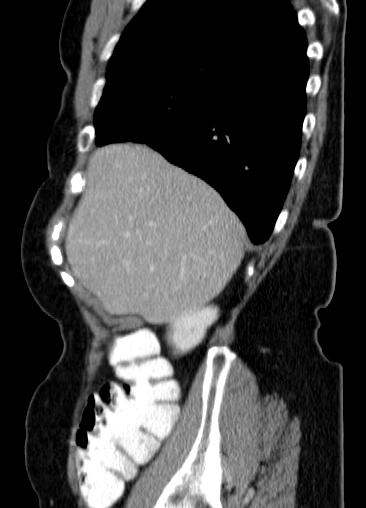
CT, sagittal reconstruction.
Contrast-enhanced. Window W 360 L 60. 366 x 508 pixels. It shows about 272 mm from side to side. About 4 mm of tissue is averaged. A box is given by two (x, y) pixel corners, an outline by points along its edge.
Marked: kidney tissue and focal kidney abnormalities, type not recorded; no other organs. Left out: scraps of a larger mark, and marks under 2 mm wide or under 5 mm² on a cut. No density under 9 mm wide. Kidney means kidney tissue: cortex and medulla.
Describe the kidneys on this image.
Right kidney (166, 303)-(219, 356).
No focal abnormality is marked in the right kidney on this image.